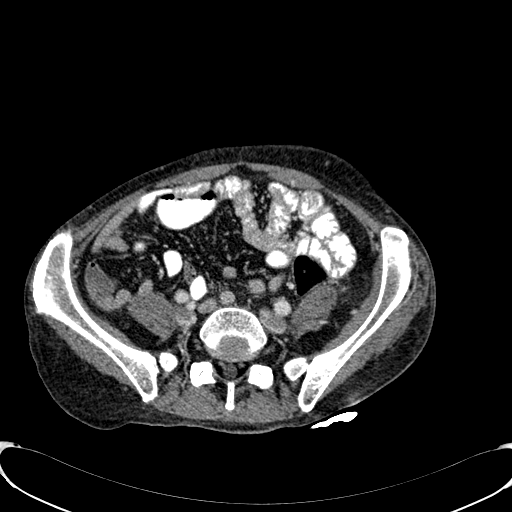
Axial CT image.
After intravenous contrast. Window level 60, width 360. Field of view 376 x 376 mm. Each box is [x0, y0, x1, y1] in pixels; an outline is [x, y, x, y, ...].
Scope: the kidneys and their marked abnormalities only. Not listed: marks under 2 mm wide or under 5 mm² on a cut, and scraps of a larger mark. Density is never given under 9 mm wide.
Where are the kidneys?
No kidney is on this slice, which lies about 6 cm below the level of the kidneys.
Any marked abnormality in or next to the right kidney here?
No.
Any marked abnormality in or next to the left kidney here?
No.